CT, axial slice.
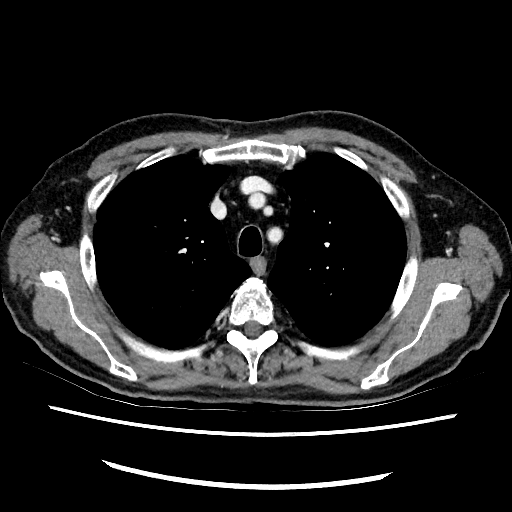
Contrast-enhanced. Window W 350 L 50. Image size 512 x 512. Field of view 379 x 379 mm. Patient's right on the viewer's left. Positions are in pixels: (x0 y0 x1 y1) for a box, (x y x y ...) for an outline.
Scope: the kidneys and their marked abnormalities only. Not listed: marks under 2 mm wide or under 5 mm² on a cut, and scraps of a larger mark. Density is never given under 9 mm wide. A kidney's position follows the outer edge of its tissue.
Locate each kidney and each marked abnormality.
No kidney is on this slice, which lies about 22 cm above the level of the kidneys.